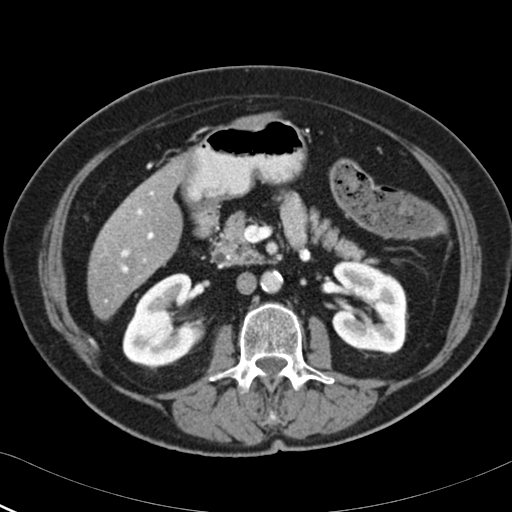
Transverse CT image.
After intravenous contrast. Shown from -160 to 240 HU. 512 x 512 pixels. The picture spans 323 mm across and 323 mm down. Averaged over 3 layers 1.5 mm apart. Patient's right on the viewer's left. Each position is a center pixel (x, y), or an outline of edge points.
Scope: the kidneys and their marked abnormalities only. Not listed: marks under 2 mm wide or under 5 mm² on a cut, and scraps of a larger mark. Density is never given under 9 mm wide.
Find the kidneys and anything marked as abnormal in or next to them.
Right kidney tissue: outline (176, 274) (185, 274) (190, 278) (188, 279) (190, 280) (191, 279) (191, 287) (189, 294) (183, 305) (178, 306) (176, 301) (173, 300) (166, 308) (166, 310) (171, 317) (170, 324) (173, 326) (175, 330) (179, 330) (182, 327) (200, 329) (202, 336) (182, 356) (163, 365) (152, 365) (135, 362) (125, 354) (123, 350) (123, 340) (126, 330) (135, 316) (137, 306) (144, 296) (159, 282) (166, 279) (166, 277); the slice crosses its interpolar region. Left kidney tissue: outline (345, 263) (355, 263) (376, 270) (396, 281) (402, 288) (405, 296) (405, 338) (401, 347) (394, 352) (383, 352) (385, 351) (372, 348) (356, 348) (346, 341) (333, 327) (333, 318) (339, 313) (349, 313) (358, 322) (363, 323) (367, 327) (371, 327) (379, 324) (383, 325) (385, 323) (381, 318) (380, 312) (377, 309) (379, 301) (375, 296) (368, 296) (362, 292) (356, 293) (353, 289) (344, 286) (342, 282) (338, 279) (335, 274) (335, 268) (338, 265).
No focal abnormality is marked in either kidney on this image.